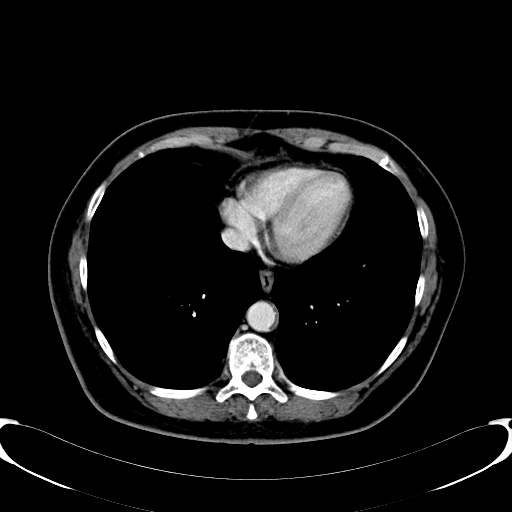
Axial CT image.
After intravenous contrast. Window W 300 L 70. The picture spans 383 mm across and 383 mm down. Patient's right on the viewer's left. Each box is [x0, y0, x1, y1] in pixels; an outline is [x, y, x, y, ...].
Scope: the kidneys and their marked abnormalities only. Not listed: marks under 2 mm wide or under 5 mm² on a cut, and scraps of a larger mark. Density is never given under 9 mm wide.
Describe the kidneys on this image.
No kidney is on this slice, which lies roughly 7 cm above the level of the kidneys.